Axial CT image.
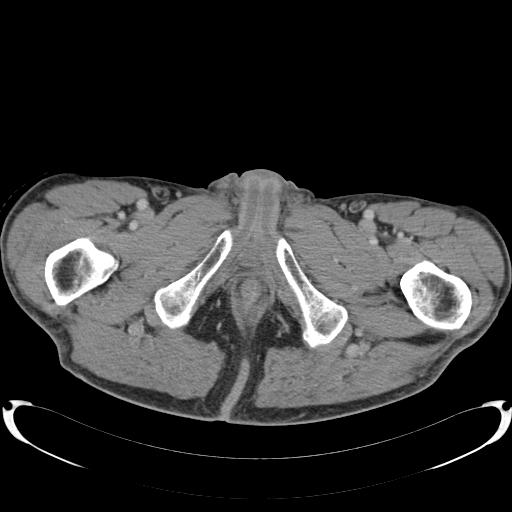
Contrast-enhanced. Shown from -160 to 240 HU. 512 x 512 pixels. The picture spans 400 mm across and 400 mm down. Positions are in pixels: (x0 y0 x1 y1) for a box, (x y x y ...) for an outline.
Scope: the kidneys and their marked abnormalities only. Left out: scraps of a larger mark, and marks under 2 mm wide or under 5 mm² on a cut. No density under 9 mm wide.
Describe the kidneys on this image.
The slice lies below the level of the kidneys, by roughly 21 cm; no kidney tissue is cut.